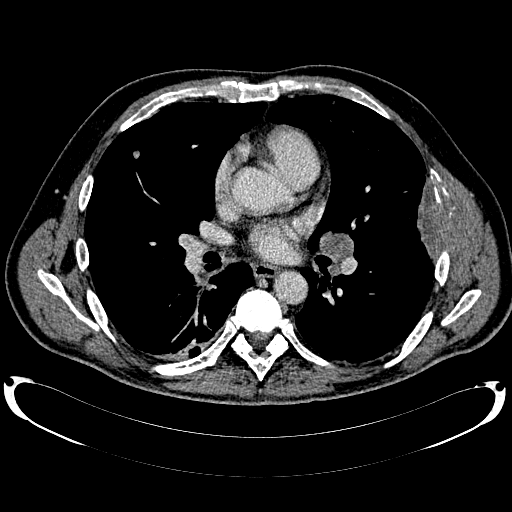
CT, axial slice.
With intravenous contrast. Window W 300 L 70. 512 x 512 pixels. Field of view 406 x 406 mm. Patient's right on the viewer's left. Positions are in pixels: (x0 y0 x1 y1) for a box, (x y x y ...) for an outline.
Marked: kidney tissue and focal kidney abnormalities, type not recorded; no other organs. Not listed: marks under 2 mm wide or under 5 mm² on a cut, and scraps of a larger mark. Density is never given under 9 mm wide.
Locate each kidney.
The slice lies above the level of the kidneys, by roughly 14 cm; no kidney tissue is cut.
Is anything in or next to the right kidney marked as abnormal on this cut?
No.
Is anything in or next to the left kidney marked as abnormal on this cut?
No.